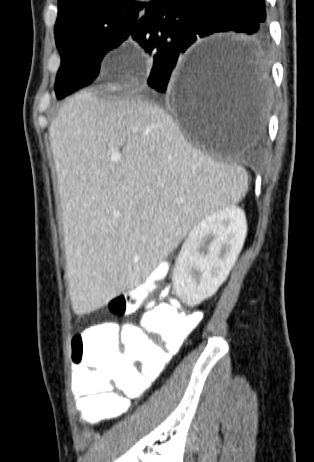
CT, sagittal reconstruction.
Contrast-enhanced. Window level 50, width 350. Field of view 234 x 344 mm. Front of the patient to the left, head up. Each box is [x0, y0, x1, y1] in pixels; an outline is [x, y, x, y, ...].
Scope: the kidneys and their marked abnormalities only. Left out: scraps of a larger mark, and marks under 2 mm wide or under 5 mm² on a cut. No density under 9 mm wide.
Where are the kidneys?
Right kidney tissue: [171, 206, 248, 306].
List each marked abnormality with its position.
The right kidney shows no marked lesion here.